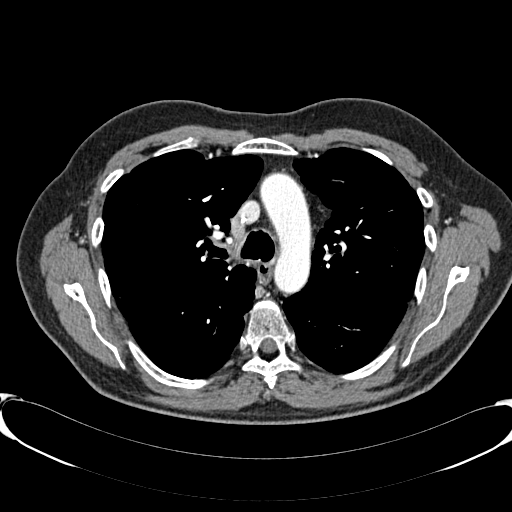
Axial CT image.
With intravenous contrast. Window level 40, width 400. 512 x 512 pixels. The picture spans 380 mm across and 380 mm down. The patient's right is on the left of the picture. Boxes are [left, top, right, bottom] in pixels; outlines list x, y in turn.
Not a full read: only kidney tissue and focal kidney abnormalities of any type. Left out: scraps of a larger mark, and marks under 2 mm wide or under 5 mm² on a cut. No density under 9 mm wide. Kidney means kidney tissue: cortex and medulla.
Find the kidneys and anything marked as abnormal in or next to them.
This slice is about 22 cm above the level of the kidneys and shows no kidney.